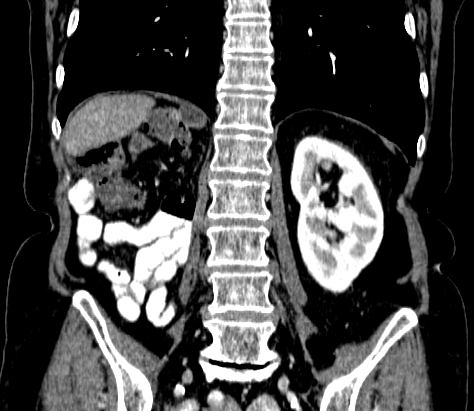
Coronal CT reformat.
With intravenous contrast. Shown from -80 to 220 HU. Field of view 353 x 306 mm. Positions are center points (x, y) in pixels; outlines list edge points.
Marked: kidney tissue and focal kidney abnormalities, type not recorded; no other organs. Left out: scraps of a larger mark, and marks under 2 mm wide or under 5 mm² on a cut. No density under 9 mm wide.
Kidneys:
The right kidney is absent. Left kidney tissue: outline (305, 137) (320, 137) (322, 139) (326, 139) (330, 143) (335, 143) (354, 155) (360, 161) (371, 177) (372, 182) (378, 192) (379, 199) (383, 208) (384, 234) (380, 241) (379, 248) (376, 251) (375, 256) (370, 264) (362, 270) (362, 272) (352, 282) (352, 284) (343, 292) (332, 292) (327, 288) (324, 288) (315, 280) (315, 278) (309, 272) (307, 265) (305, 264) (305, 261) (301, 254) (300, 245) (298, 243) (298, 220) (300, 218) (301, 209) (292, 191) (291, 173) (293, 170) (294, 156) (296, 154) (297, 145).
No focal abnormality is marked in the left kidney on this image.